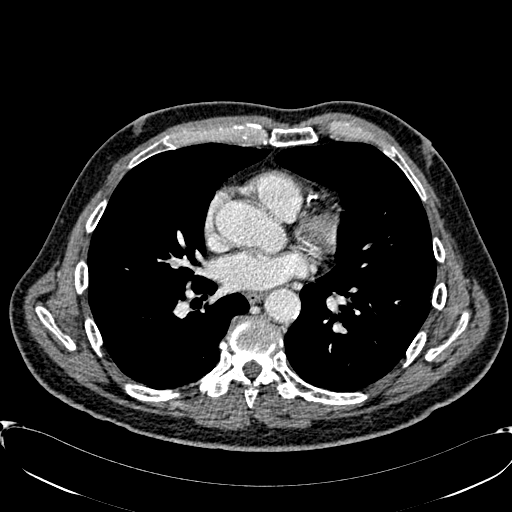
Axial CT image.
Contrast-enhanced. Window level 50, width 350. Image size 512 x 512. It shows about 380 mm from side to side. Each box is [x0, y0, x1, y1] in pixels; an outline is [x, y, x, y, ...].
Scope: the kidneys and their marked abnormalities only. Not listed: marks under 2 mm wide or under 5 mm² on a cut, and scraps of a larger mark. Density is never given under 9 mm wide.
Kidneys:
This slice is roughly 12 cm above the level of the kidney and shows no kidney.